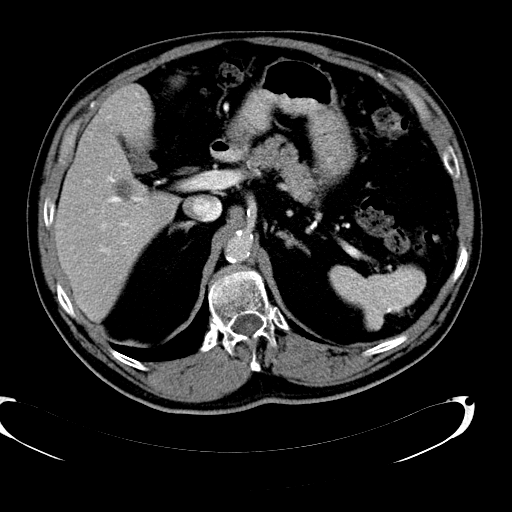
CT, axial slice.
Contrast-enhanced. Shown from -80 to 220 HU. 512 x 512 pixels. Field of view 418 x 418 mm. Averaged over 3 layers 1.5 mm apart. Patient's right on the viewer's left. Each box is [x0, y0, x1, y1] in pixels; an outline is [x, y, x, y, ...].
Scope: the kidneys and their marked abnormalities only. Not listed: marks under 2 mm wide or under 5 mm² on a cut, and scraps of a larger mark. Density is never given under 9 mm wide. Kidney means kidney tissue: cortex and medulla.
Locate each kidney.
This slice is less than 3 cm above the level of the kidneys and shows no kidney.
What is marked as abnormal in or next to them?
None.